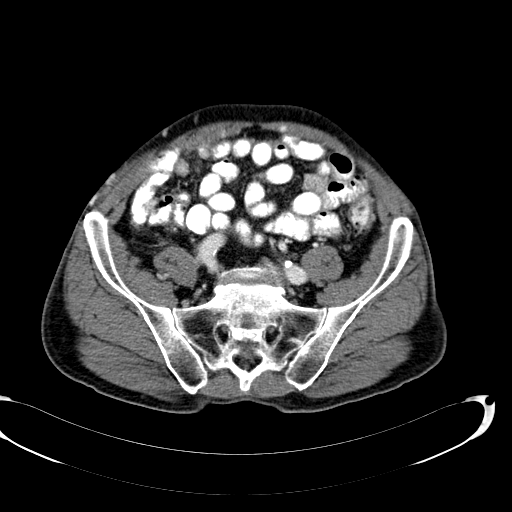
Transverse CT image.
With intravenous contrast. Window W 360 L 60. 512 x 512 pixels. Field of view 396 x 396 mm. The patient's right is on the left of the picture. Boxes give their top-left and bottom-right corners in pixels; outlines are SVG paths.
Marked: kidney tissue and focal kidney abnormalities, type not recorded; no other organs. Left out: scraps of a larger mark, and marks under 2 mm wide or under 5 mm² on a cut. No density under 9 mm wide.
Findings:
The slice lies below the level of the kidney, by about 7 cm; no kidney tissue is cut.